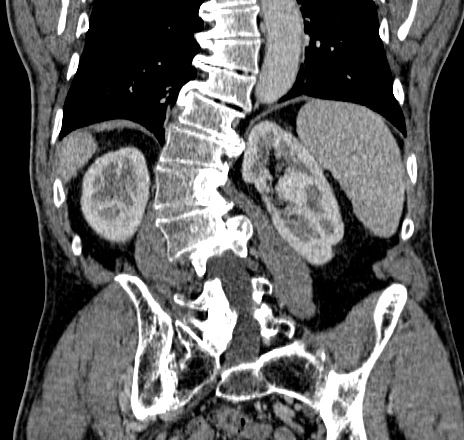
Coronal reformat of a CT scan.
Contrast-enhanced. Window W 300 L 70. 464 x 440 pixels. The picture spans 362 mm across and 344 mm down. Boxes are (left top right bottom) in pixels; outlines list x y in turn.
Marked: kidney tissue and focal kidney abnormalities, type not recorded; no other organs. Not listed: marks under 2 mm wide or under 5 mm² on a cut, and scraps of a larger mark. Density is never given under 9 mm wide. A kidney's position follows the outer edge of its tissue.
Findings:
Right kidney tissue: outline (125 144 131 144 134 148 138 148 146 159 146 166 148 175 150 177 150 192 148 193 148 200 145 208 145 213 143 215 141 224 136 231 136 234 127 242 116 244 96 234 84 218 81 205 82 184 84 175 99 157 111 150 117 150 119 148 122 148). Left kidney tissue: outline (262 121 271 121 282 129 289 132 310 152 314 157 319 168 324 173 326 181 329 183 331 190 337 200 344 225 344 234 342 240 334 247 333 257 325 265 311 265 310 263 305 261 288 244 287 241 278 234 274 225 275 223 273 218 267 211 261 194 251 184 247 184 244 182 242 177 242 163 247 145 247 140 248 137 251 135 253 129).
No focal lesion is recorded in either kidney on this cut.